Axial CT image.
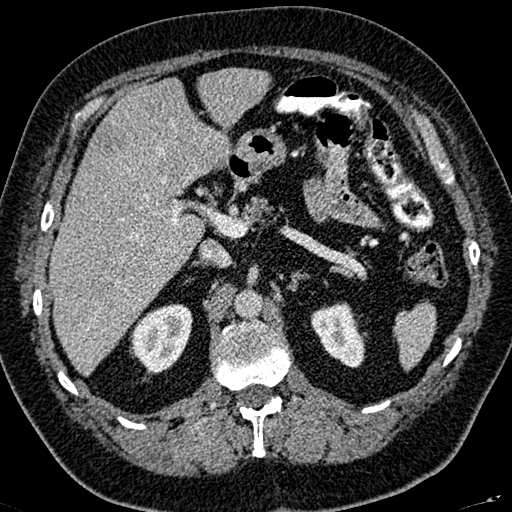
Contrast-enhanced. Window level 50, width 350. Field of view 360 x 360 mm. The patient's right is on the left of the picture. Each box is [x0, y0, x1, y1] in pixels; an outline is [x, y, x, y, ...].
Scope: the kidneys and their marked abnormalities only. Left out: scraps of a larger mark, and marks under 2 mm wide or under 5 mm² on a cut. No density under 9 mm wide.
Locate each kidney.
Right kidney tissue: [130, 302, 194, 374], cut through its upper third. Left kidney [309, 301, 368, 369]; the slice crosses its upper third.
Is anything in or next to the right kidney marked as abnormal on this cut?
No. No focal abnormality is marked in the right kidney on this image.
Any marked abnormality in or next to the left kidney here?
No. No lesion is recorded in the left kidney on this cut.